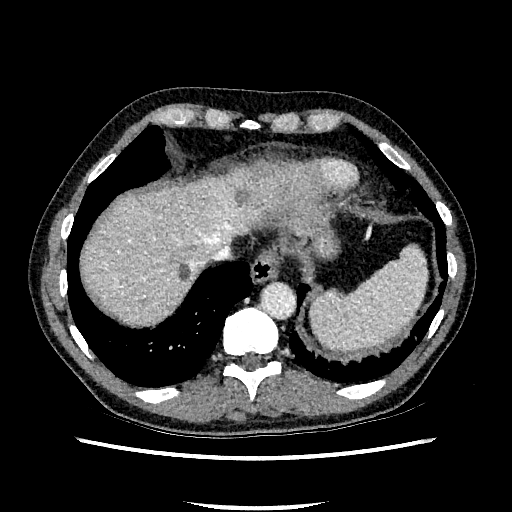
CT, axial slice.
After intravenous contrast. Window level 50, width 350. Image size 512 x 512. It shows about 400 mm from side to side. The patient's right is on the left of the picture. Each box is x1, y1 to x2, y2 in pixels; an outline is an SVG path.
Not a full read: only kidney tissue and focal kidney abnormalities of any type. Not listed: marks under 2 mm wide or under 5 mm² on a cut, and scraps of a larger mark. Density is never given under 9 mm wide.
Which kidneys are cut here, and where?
This slice is about 5 cm above the level of the kidneys and shows no kidney.
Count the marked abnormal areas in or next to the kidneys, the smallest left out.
None.